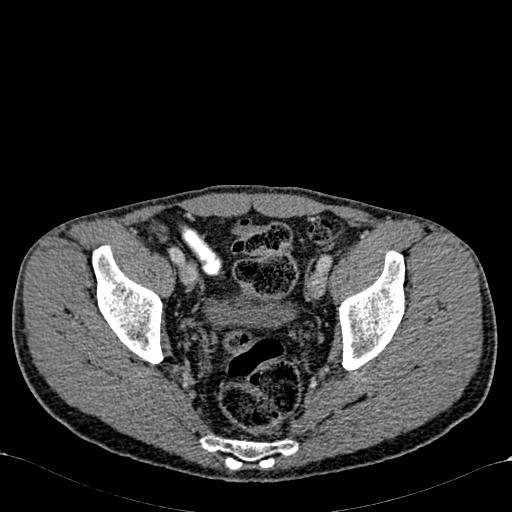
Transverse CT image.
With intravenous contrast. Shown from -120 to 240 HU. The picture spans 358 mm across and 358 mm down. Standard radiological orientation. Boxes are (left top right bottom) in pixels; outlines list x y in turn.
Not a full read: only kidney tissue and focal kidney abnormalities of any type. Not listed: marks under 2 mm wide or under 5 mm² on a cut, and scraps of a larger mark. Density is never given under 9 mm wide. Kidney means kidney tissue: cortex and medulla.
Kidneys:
This slice is about 13 cm below the level of the kidney and shows no kidney.